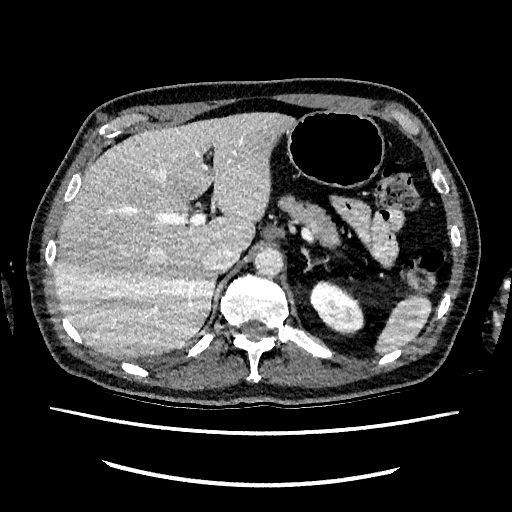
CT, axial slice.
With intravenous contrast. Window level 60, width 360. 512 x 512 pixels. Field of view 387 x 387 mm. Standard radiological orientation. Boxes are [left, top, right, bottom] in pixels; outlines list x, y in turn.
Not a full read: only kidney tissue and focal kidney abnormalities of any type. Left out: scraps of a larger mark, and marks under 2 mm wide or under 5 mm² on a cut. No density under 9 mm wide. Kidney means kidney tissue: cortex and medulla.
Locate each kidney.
The right kidney is not seen on this cut. Left kidney tissue: outline [323, 282, 331, 283, 337, 288, 339, 288, 346, 296, 355, 300, 359, 304, 361, 313, 363, 314, 363, 325, 359, 329, 353, 332, 336, 331, 335, 329, 329, 327, 320, 318, 318, 311, 312, 304, 311, 296, 312, 292, 315, 290, 315, 287], cut through its upper third.
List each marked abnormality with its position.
No abnormality is recorded in the left kidney on this cut.